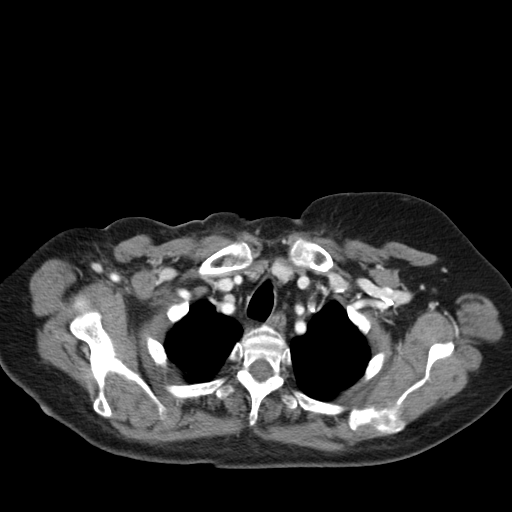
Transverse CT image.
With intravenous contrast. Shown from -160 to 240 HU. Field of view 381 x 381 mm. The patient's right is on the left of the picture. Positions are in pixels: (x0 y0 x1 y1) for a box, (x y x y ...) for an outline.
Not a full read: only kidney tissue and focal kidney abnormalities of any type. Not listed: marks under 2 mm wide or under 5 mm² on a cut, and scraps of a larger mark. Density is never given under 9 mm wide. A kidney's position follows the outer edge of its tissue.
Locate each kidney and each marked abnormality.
This slice is roughly 18 cm above the level of the kidneys and shows no kidney.